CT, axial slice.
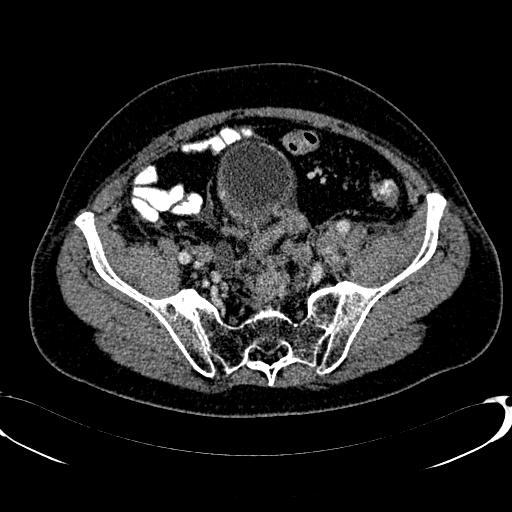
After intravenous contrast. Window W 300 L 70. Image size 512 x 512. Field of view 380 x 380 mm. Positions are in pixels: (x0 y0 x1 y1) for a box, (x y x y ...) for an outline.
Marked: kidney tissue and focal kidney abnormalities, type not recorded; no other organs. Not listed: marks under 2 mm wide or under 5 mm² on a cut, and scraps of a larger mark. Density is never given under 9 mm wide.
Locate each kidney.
The slice lies below the level of the kidneys, by about 9 cm; no kidney tissue is cut.
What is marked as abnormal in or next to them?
None.